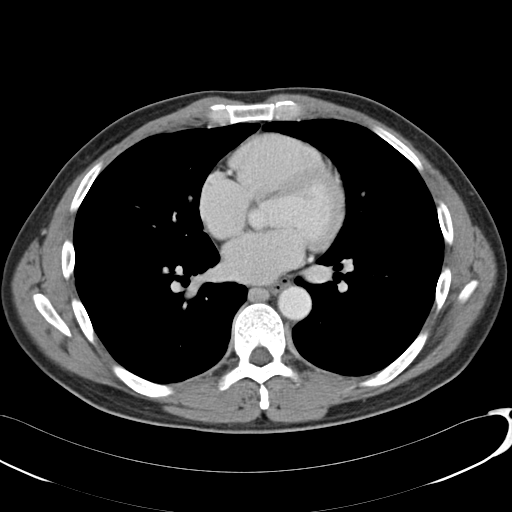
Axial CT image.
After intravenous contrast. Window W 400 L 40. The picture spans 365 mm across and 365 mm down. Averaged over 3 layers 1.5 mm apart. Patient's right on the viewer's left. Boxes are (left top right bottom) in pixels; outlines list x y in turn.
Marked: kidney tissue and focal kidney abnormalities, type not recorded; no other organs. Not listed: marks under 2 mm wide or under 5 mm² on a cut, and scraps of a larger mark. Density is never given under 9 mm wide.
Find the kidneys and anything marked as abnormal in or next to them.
The slice lies above the level of the kidneys, by roughly 12 cm; no kidney tissue is cut.